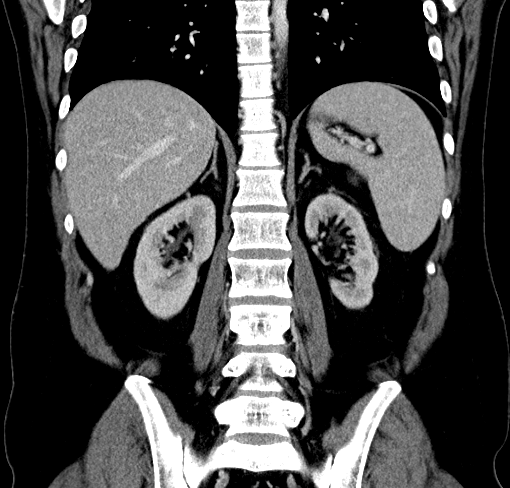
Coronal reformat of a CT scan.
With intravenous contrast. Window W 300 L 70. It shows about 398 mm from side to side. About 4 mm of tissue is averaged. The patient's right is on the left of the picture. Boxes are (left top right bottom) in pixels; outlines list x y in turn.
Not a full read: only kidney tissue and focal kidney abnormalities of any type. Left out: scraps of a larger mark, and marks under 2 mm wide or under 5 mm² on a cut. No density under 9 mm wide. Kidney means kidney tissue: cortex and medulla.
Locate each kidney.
Right kidney tissue: (133 193 218 320). The left renal parenchyma is at (303 190 380 311).
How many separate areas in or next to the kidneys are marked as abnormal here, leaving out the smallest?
None.
No abnormality is recorded in either kidney on this cut.